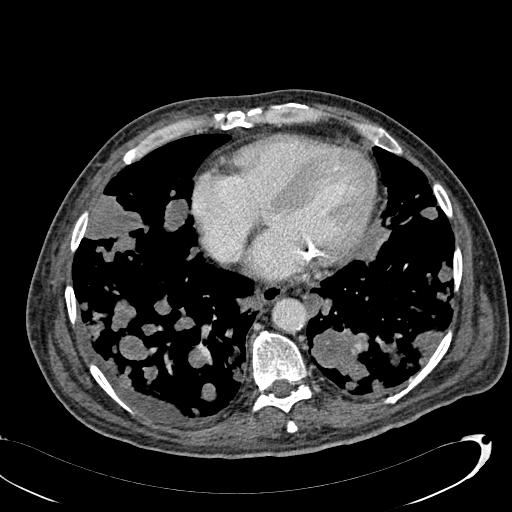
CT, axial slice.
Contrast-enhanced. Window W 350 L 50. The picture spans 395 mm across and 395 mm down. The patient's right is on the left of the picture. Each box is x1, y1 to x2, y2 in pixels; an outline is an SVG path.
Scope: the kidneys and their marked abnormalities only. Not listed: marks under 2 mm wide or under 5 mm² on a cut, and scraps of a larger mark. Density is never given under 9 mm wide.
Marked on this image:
No kidney is on this slice, which lies about 7 cm above the level of the kidneys.